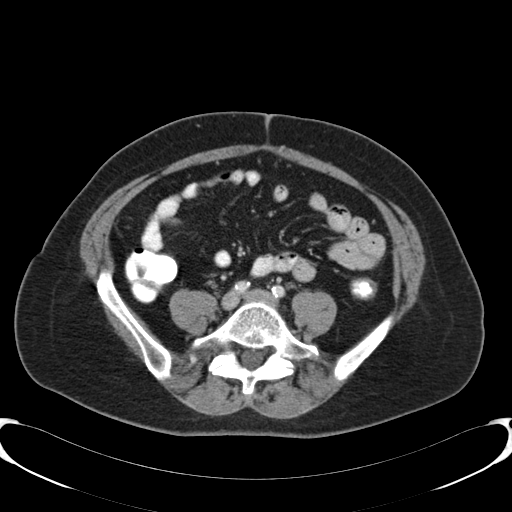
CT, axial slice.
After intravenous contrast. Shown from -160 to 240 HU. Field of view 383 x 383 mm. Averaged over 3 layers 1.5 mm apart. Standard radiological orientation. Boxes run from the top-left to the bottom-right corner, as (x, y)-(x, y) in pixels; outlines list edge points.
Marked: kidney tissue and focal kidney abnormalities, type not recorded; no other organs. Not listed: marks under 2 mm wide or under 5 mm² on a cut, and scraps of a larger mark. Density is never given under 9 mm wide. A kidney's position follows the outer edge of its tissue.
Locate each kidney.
No kidney is on this slice, which lies about 3 cm below the level of the kidneys.
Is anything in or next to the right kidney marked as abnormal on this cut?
No.
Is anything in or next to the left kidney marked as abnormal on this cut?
No.